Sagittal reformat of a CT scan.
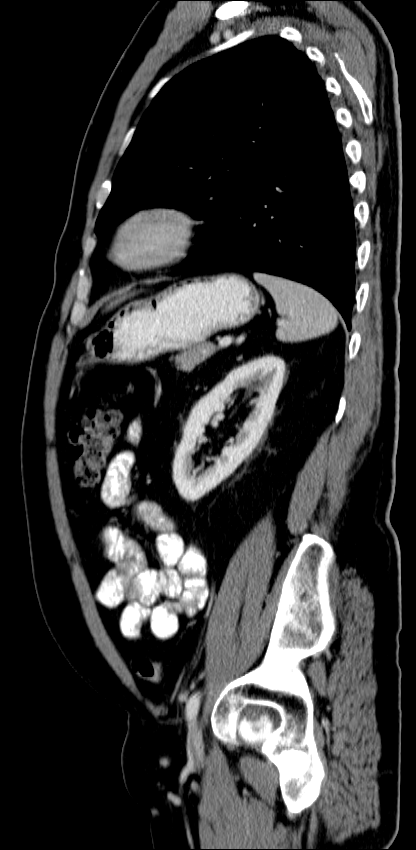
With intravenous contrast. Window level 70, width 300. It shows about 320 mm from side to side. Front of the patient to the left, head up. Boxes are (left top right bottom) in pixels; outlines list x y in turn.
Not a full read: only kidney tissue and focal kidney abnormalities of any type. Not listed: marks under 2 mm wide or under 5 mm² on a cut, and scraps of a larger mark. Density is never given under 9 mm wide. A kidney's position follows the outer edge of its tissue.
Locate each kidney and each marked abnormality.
The left renal parenchyma is at (171 353 287 502).
No abnormality is recorded in the left kidney on this cut.